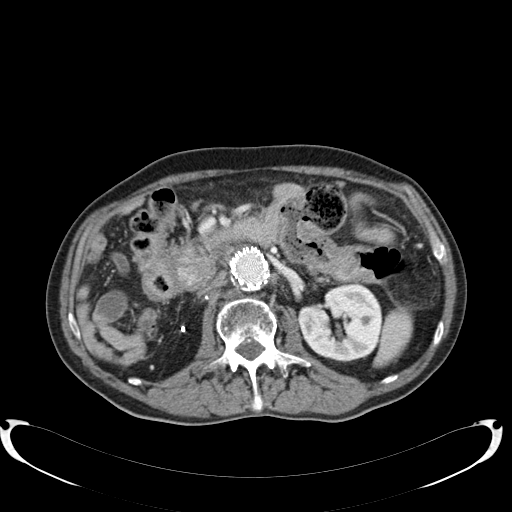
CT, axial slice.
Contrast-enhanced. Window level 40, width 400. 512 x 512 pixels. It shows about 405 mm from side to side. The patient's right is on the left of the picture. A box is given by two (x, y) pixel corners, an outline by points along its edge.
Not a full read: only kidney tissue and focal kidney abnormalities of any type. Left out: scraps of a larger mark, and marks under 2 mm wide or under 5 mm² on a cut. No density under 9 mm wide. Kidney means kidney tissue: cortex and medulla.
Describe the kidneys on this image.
There is no right kidney. Left kidney tissue: (296, 282)-(384, 364), at the level of its interpolar region.
The left kidney has a focal abnormality of 8 mm, lateral part, at (360, 315)-(372, 325).